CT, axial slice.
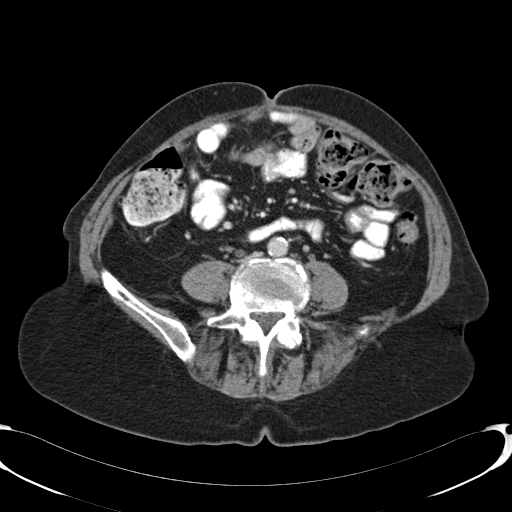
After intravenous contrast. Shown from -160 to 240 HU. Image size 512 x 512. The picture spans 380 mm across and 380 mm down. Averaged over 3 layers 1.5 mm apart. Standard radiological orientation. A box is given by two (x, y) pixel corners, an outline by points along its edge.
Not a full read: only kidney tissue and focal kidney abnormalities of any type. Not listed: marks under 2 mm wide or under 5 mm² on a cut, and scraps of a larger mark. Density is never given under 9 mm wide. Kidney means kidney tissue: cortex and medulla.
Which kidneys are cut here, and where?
The slice lies below the level of the kidneys, by less than 3 cm; no kidney tissue is cut.
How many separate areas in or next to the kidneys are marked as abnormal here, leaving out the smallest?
None.